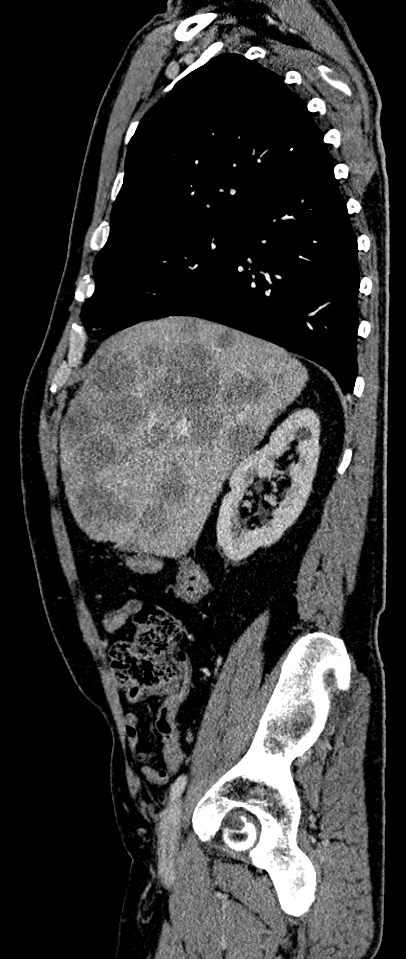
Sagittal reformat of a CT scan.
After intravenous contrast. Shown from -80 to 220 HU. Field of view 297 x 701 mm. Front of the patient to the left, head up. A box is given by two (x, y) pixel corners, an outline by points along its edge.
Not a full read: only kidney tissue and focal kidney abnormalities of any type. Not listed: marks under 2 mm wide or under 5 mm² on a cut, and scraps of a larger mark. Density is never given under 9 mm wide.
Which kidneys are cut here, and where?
Right kidney tissue: (214, 407)-(322, 565).
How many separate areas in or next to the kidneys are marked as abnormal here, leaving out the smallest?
One.
Lesion of the right kidney, upper third, 13 x 12 mm, at (293, 426)-(313, 443); average density 25 HU, hypodense to the adjacent parenchyma (120 HU).